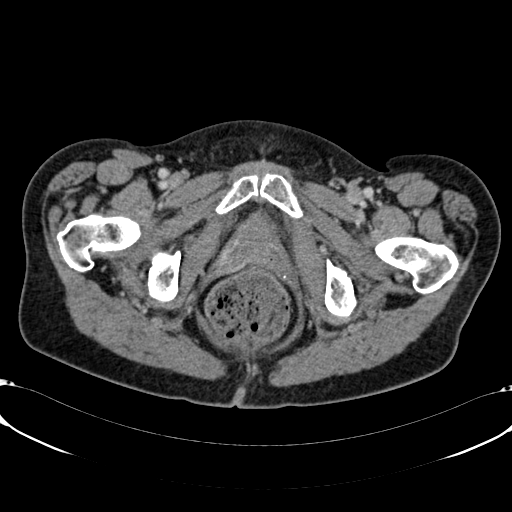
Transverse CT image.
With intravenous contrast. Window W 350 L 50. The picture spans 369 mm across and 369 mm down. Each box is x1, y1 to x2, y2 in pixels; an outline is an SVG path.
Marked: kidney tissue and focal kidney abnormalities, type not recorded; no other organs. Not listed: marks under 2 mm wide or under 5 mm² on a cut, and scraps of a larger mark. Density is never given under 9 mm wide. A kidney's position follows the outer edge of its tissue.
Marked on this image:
This slice is about 18 cm below the level of the kidneys and shows no kidney.